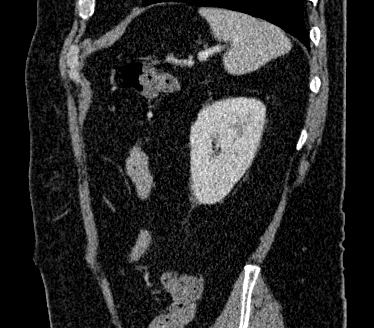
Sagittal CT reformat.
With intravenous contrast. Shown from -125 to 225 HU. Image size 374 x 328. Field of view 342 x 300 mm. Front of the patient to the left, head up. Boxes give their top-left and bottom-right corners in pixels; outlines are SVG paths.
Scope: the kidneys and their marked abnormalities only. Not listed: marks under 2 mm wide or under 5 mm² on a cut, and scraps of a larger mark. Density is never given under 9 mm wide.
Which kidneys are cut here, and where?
Left kidney x1=188 y1=95 x2=268 y2=206.
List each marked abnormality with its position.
The left kidney shows no marked lesion here.